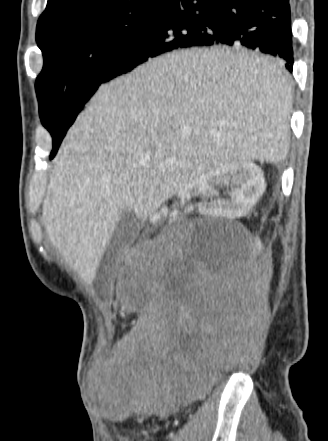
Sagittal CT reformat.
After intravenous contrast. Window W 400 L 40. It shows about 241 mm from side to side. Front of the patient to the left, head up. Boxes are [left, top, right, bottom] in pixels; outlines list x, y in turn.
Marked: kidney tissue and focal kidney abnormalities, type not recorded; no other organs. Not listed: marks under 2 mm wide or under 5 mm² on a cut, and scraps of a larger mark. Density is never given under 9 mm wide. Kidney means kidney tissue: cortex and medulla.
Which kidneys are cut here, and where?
Right kidney tissue: [177, 161, 268, 221].
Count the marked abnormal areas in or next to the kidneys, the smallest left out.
None.
The right kidney shows no marked focal lesion here.